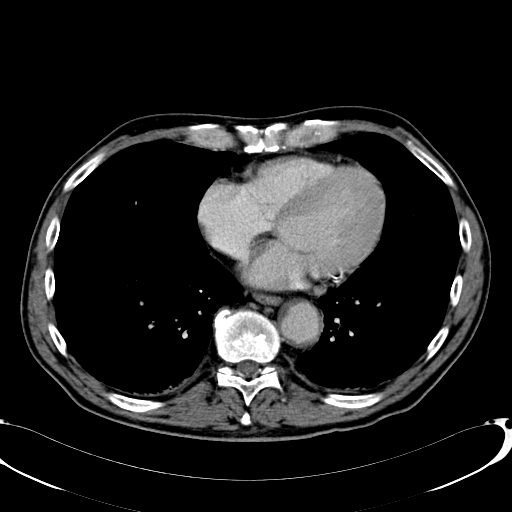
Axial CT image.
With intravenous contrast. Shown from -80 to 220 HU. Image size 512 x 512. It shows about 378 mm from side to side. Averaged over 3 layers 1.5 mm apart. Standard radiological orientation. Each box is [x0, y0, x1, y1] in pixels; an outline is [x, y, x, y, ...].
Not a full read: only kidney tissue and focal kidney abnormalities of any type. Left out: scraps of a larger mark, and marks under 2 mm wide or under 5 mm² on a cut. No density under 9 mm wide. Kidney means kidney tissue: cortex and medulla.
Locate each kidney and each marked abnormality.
The slice lies above the level of the kidneys, by roughly 10 cm; no kidney tissue is cut.